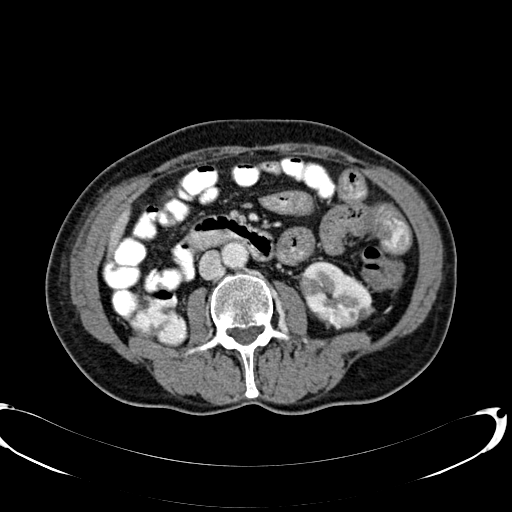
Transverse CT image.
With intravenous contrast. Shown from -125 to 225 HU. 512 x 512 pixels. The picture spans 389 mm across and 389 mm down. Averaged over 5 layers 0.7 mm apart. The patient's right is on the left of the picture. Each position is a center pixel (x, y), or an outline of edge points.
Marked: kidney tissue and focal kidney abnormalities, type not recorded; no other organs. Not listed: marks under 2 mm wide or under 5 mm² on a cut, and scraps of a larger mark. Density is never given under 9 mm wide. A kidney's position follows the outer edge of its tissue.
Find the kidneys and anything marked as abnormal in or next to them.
The right kidney is not seen on this cut. Left kidney tissue: outline (316, 262) (330, 263) (361, 283) (371, 295) (372, 310) (367, 312) (365, 308) (361, 309) (359, 311) (360, 321) (343, 328) (331, 326) (315, 315) (309, 309) (304, 297) (309, 295) (315, 295) (320, 292) (323, 289) (323, 288) (313, 279) (307, 276) (302, 276) (302, 273) (310, 265), cut through its lower pole.
| Finding and side | Description | Size on this cut | Attenuation | Position |
|---|---|---|---|---|
| lesion, left kidney | medial part | 18 x 14 mm | attenuation near 65 HU, hypodense to the adjacent parenchyma (120 HU) | center (311, 286) |
| lesion, left kidney | posterolateral part | 8 x 7 mm | - | center (363, 313) |